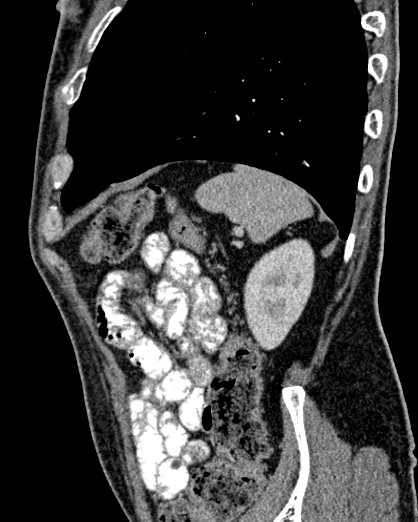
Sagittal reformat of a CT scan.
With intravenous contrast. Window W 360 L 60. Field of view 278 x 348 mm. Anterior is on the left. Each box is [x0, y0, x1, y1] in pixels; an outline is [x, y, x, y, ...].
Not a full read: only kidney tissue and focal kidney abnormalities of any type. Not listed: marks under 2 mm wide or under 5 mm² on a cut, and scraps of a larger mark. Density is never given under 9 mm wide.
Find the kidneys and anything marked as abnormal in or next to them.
Left kidney [243, 238, 316, 352].
No focal abnormality is marked in the left kidney on this image.